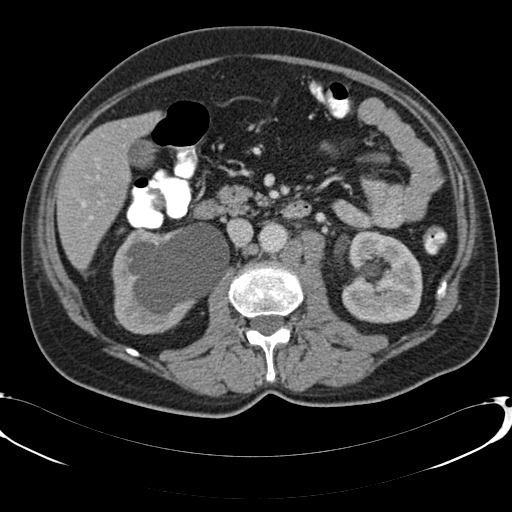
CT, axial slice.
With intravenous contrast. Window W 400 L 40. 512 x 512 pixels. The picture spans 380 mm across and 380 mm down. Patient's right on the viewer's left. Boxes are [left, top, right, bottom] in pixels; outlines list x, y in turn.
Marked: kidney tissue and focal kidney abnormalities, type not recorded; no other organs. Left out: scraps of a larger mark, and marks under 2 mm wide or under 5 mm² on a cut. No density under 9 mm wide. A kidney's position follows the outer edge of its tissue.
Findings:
Right kidney tissue: outline [138, 229, 145, 229, 145, 231, 148, 231, 149, 233, 159, 238, 161, 244, 157, 247, 147, 244, 139, 245, 134, 247, 129, 254, 130, 260, 127, 263, 127, 267, 134, 275, 139, 276, 133, 289, 134, 296, 137, 302, 142, 308, 154, 314, 159, 315, 166, 313, 179, 303, 190, 303, 190, 309, 183, 319, 175, 326, 166, 330, 163, 333, 133, 333, 133, 331, 127, 329, 118, 321, 115, 314, 116, 289, 113, 281, 113, 262, 117, 252, 125, 239, 132, 232]. Left kidney tissue: outline [362, 232, 376, 232, 383, 234, 384, 236, 396, 238, 398, 241, 406, 245, 410, 249, 415, 258, 418, 260, 420, 268, 422, 269, 423, 291, 422, 298, 420, 299, 419, 309, 412, 317, 403, 319, 402, 321, 395, 322, 365, 321, 364, 319, 357, 318, 355, 315, 350, 313, 348, 308, 344, 305, 342, 294, 344, 293, 345, 287, 351, 284, 354, 279, 364, 278, 366, 282, 371, 283, 373, 286, 376, 286, 391, 271, 391, 265, 388, 264, 380, 256, 374, 256, 372, 260, 367, 261, 362, 267, 358, 269, 354, 268, 350, 263, 350, 247, 352, 246, 353, 238, 358, 233].
No focal abnormality is recorded in either kidney on this cut.